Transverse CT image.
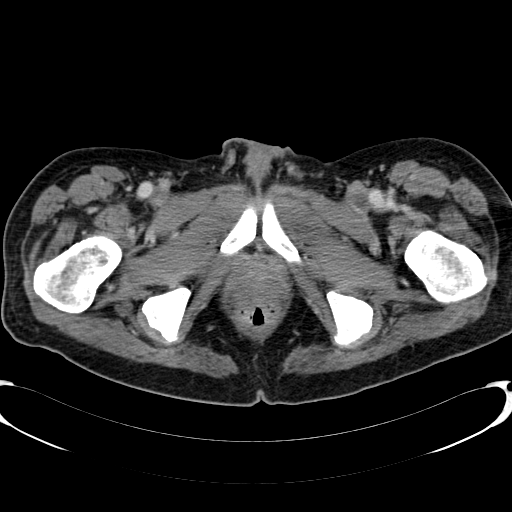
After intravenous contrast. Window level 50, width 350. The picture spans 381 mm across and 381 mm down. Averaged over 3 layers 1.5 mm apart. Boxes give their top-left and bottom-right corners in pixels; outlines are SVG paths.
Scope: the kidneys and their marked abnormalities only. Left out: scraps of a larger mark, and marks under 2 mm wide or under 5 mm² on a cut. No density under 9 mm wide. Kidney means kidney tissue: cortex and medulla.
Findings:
The slice lies below the level of the kidneys, by roughly 23 cm; no kidney tissue is cut.